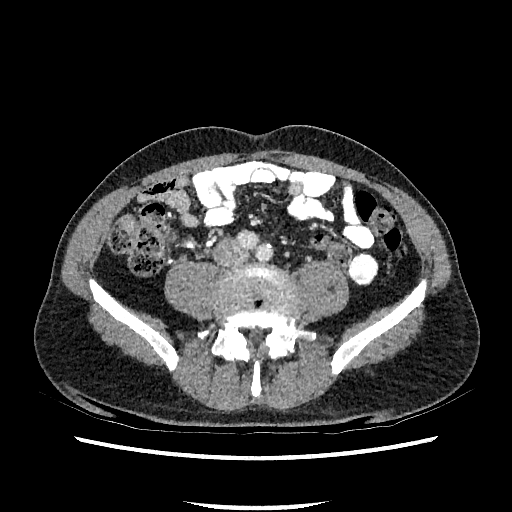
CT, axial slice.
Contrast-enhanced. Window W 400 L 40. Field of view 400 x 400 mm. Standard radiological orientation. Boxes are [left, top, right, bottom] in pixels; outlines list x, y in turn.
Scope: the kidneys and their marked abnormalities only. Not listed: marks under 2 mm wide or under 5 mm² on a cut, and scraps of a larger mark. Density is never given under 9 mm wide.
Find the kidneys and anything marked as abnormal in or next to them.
No kidney is on this slice, which lies roughly 6 cm below the level of the kidneys.